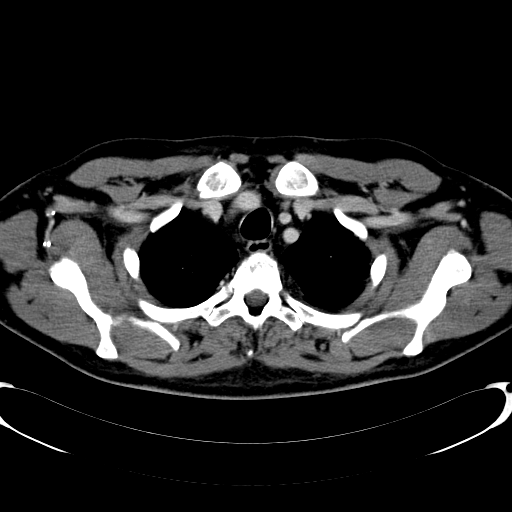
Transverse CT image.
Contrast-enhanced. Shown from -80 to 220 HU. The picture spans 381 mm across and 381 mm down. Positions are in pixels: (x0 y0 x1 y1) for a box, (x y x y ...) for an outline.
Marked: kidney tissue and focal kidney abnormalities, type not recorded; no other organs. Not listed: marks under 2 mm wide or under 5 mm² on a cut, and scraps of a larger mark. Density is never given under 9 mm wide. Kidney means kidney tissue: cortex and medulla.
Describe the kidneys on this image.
The slice lies above the level of the kidneys, by about 21 cm; no kidney tissue is cut.